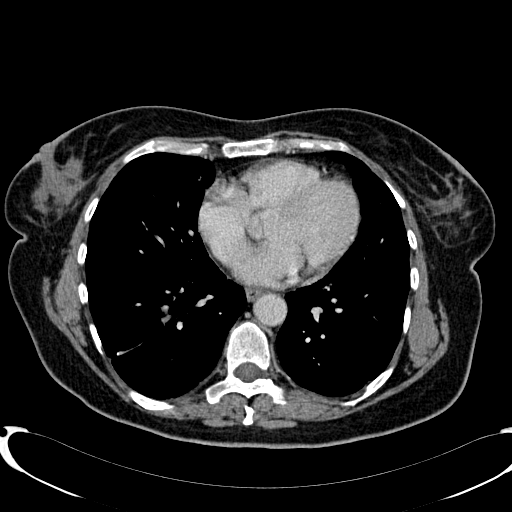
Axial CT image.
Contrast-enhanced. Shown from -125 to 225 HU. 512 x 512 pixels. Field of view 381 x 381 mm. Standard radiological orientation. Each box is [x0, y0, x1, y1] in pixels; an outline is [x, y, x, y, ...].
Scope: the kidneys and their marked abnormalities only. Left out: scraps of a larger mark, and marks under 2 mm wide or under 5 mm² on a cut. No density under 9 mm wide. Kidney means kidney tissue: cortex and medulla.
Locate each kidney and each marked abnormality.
The slice lies above the level of the kidneys, by roughly 9 cm; no kidney tissue is cut.